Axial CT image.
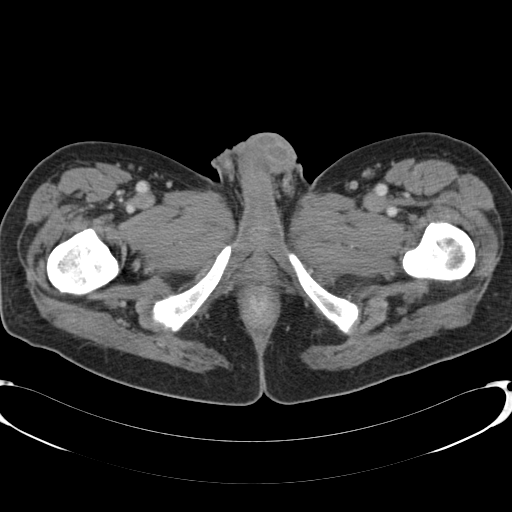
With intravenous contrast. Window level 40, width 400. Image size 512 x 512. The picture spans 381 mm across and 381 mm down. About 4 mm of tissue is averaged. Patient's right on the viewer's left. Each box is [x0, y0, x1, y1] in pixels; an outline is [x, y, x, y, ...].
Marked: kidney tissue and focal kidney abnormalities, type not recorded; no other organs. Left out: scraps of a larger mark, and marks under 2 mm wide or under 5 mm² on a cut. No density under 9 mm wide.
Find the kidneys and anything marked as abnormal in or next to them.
This slice is roughly 25 cm below the level of the kidneys and shows no kidney.